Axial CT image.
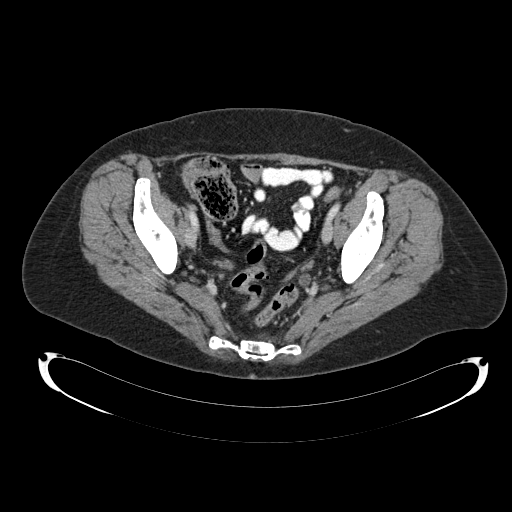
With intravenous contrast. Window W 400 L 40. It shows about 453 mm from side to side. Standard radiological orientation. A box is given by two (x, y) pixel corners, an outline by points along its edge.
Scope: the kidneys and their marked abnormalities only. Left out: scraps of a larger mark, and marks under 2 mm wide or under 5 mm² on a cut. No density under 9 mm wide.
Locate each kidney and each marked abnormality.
The slice lies below the level of the kidneys, by roughly 10 cm; no kidney tissue is cut.